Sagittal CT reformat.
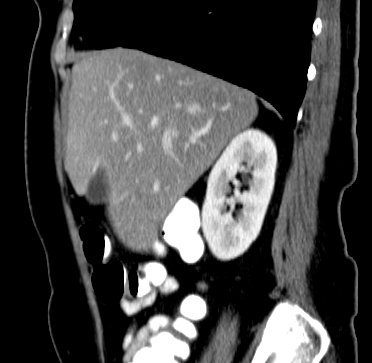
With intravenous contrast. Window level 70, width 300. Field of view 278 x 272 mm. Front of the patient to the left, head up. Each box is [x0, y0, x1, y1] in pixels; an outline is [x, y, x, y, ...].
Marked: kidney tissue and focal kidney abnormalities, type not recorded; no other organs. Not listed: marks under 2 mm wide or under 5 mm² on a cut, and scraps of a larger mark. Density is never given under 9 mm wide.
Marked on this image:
Right kidney tissue: outline [251, 128, 260, 129, 268, 136, 272, 137, 275, 142, 277, 148, 275, 184, 263, 220, 262, 227, 257, 238, 243, 255, 235, 259, 223, 261, 213, 256, 205, 238, 204, 230, 202, 227, 201, 211, 204, 206, 207, 181, 209, 173, 214, 163, 219, 158, 231, 140, 244, 130].
The right kidney shows no marked focal abnormality here.